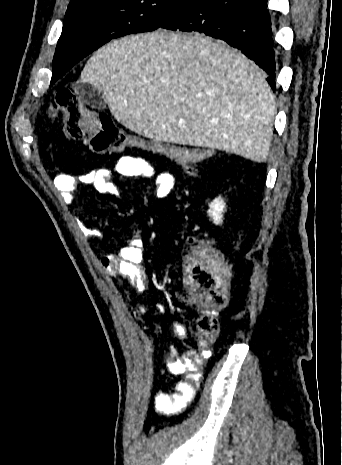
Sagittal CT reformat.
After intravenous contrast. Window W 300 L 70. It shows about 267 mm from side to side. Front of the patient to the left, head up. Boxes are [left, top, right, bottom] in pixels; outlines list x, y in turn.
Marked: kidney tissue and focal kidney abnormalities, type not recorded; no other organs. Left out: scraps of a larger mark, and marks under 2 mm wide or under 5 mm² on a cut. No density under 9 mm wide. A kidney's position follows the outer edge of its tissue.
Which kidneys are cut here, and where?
Right kidney tissue: outline [218, 197, 222, 197, 227, 204, 226, 210, 223, 214, 223, 220, 221, 222, 211, 222, 211, 220, 208, 217, 210, 203, 214, 198].
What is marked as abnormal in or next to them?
The right kidney shows no marked focal abnormality here.